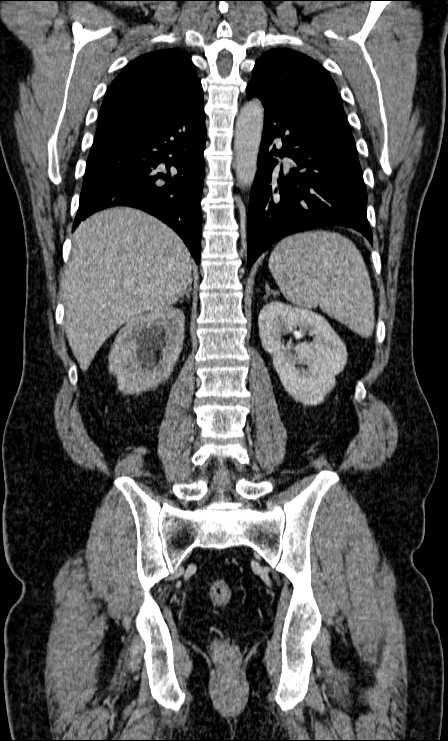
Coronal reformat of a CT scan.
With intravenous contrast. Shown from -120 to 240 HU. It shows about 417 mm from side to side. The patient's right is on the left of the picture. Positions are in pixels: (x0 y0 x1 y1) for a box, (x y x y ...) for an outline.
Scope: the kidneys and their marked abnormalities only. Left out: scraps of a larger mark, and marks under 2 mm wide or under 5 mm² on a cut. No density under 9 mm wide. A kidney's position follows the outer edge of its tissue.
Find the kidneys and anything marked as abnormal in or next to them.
The right renal parenchyma is at (107 306 187 395). Left kidney (257 299 349 406).
No focal abnormality is marked in either kidney on this image.